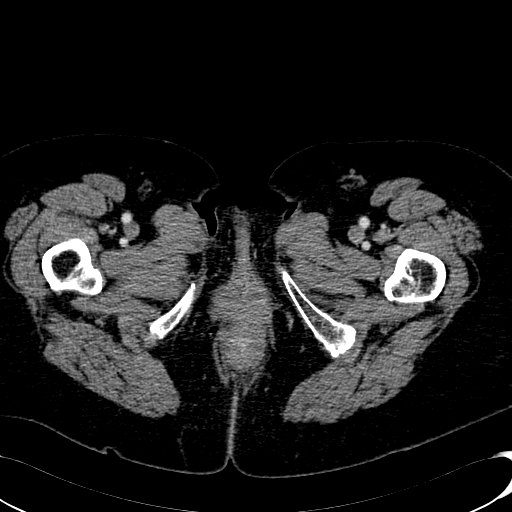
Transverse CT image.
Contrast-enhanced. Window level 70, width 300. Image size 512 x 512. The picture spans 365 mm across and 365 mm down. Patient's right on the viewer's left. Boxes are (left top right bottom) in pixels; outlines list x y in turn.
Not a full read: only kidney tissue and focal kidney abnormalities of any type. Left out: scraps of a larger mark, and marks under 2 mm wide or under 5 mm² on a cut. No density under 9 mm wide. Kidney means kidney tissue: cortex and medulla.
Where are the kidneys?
This slice is about 20 cm below the level of the kidneys and shows no kidney.
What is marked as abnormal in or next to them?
None.